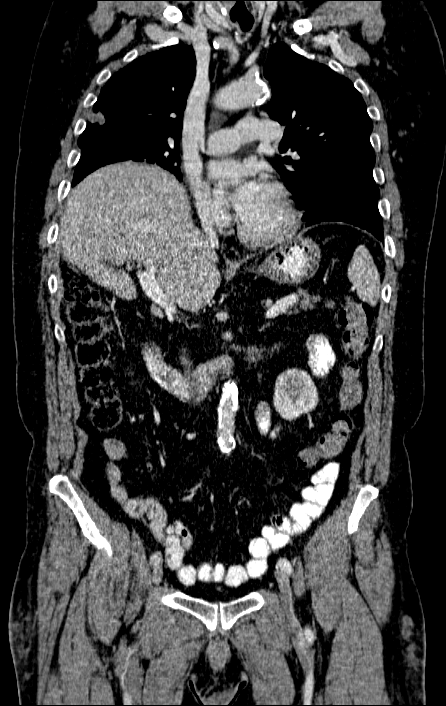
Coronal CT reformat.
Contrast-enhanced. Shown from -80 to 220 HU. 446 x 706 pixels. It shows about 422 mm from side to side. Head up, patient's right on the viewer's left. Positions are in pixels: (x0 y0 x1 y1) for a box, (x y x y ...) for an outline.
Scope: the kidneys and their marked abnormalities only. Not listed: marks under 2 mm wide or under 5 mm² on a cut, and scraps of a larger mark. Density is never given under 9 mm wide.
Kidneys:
No right kidney on this image. Left kidney tissue: (272 367 320 422).
No lesion is recorded in the left kidney on this cut.